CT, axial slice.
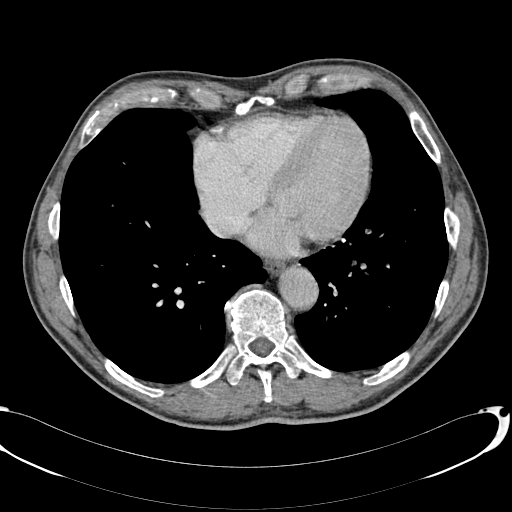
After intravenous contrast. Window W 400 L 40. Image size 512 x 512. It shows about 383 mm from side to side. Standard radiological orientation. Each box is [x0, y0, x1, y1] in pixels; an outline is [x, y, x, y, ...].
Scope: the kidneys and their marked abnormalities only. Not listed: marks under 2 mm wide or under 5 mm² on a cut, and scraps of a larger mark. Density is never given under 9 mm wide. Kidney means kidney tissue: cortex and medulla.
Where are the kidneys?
No kidney is on this slice, which lies roughly 9 cm above the level of the kidneys.
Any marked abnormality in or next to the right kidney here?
No.
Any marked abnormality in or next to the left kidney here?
No.